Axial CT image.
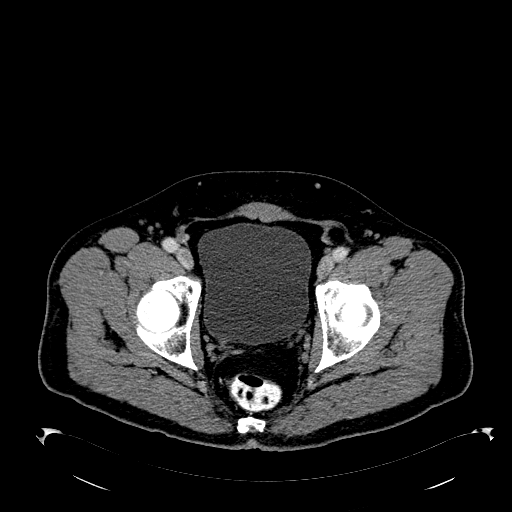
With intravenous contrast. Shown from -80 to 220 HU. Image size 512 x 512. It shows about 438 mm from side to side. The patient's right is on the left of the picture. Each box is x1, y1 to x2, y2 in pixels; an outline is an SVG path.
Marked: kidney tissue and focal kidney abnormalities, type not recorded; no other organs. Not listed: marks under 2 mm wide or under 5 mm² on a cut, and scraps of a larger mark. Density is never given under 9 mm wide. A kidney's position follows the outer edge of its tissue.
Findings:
The slice lies below the level of the kidneys, by about 15 cm; no kidney tissue is cut.